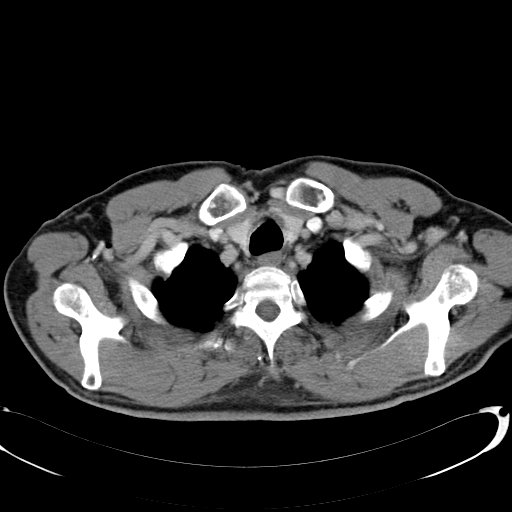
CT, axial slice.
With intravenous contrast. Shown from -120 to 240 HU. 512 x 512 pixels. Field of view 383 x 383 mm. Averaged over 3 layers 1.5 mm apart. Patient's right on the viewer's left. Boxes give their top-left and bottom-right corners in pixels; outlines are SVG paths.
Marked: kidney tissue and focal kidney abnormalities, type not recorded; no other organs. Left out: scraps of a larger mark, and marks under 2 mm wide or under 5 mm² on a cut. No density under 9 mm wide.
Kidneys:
No kidney is on this slice, which lies roughly 29 cm above the level of the kidneys.